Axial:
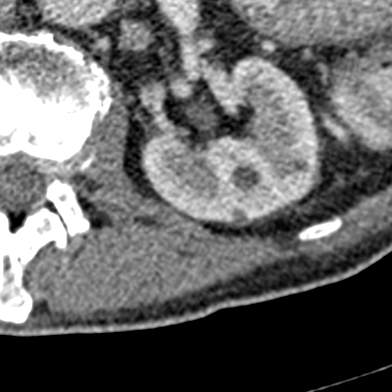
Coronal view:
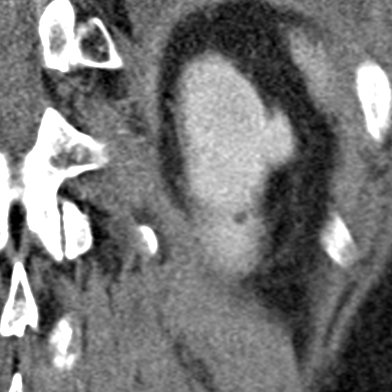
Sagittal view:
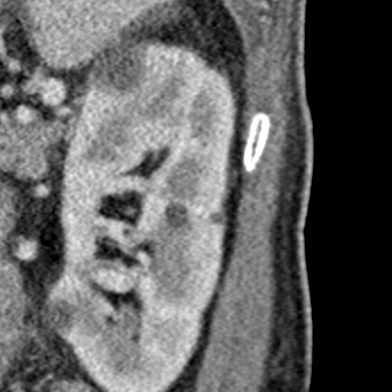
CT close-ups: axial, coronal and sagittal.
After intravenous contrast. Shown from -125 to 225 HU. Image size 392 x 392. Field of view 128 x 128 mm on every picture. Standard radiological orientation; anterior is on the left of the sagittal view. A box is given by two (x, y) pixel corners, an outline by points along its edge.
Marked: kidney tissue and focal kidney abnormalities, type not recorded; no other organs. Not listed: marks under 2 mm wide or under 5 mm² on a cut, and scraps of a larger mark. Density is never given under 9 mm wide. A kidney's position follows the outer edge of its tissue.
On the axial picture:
Left kidney (137, 55)-(322, 227); the slice crosses its mid portion.
| Finding and side | Description | Size on this cut | Attenuation | Position |
|---|---|---|---|---|
| abnormality, left kidney | posterior part | 7 x 5 mm | - | (228, 205)-(252, 229) |
| abnormality, left kidney | - | 10 x 10 mm | about -5 HU inside, close to water in density, darker than the nearby kidney tissue (about 115 HU) | (230, 161)-(263, 190) |
| abnormality, left kidney | under 5 mm on this cut | - | - | (293, 157)-(308, 172) |
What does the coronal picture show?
Left kidney tissue: (175, 53)-(302, 278).
| Finding and side | Description | Size on this cut | Attenuation | Position |
|---|---|---|---|---|
| abnormality, left kidney | - | - | - | (230, 212)-(251, 226) |
| abnormality, left kidney | smaller than 5 mm in this plane | - | - | (261, 107)-(278, 122) |
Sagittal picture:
Left kidney tissue: outline (134, 38) (149, 39) (159, 45) (185, 54) (201, 62) (218, 72) (231, 85) (236, 93) (234, 98) (232, 134) (229, 143) (225, 205) (219, 214) (213, 215) (210, 218) (214, 223) (221, 223) (225, 227) (225, 237) (220, 244) (220, 271) (218, 281) (204, 310) (200, 332) (191, 356) (176, 380) (164, 391) (106, 391) (80, 364) (75, 349) (62, 335) (68, 326) (74, 309) (63, 304) (55, 304) (48, 307) (46, 301) (49, 289) (61, 277) (65, 262) (65, 244) (62, 236) (64, 162) (70, 144) (83, 79) (87, 72) (92, 73) (96, 81) (112, 96) (142, 89) (145, 84) (138, 53) (131, 42).
| Finding and side | Description | Size on this cut | Attenuation | Position |
|---|---|---|---|---|
| abnormality, left kidney | seen only at its margin on this cut | - | - | (42, 301)-(77, 333) |
| abnormality, left kidney | anterior upper pole | 19 x 18 mm | - | (91, 41)-(147, 98) |
| abnormality, left kidney | posterior mid portion | - | - | (162, 212)-(190, 230) |
| abnormality, left kidney | posterior mid portion | - | - | (208, 212)-(228, 225) |
The abnormality at (228, 205)-(252, 229) (axial), (230, 212)-(251, 226) (coronal) and (208, 212)-(228, 225) (sagittal) is one and the same: left kidney, posterior mid portion, axial size 7 x 5 mm.